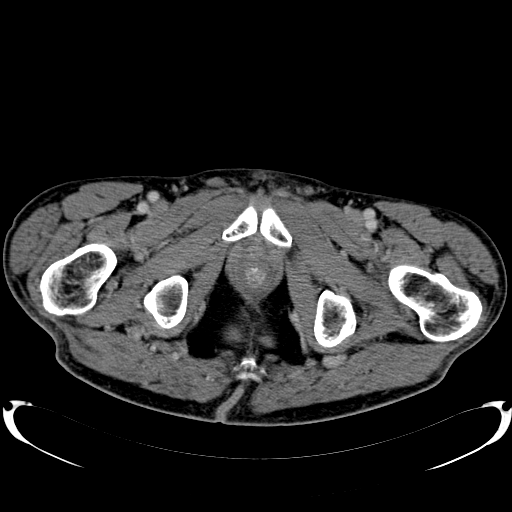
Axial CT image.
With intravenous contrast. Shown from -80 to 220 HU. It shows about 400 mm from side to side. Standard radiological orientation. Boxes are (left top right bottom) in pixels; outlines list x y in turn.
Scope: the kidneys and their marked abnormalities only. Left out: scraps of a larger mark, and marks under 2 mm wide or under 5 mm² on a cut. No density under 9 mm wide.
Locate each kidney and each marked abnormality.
This slice is about 18 cm below the level of the kidneys and shows no kidney.